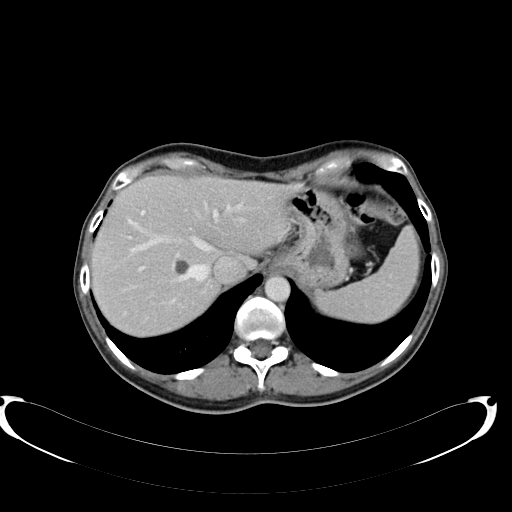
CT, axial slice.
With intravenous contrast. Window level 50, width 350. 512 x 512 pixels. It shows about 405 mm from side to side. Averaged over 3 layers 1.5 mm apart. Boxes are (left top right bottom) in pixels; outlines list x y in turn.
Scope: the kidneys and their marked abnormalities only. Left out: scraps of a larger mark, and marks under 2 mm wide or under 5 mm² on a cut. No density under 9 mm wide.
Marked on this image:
No kidney is on this slice, which lies less than 3 cm above the level of the kidney.